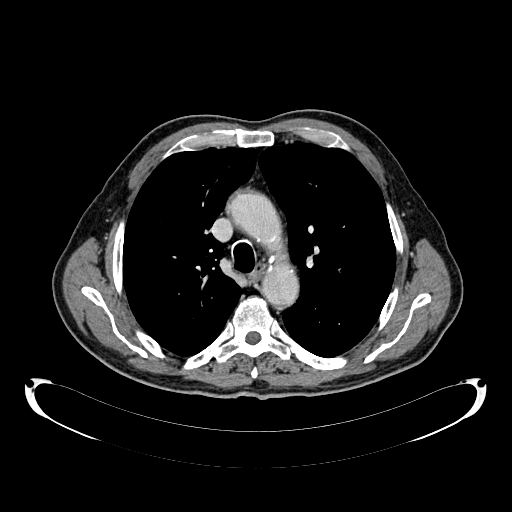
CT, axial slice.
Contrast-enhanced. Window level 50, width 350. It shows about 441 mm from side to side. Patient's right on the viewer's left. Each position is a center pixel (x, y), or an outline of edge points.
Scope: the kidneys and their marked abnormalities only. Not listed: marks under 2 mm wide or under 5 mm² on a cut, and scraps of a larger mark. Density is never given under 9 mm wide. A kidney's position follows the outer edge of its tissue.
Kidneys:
No kidney is on this slice, which lies roughly 18 cm above the level of the kidneys.